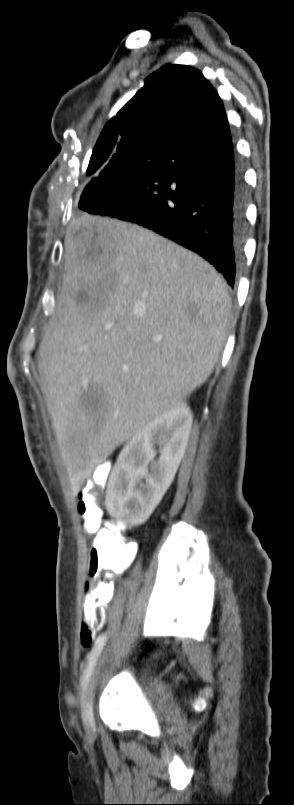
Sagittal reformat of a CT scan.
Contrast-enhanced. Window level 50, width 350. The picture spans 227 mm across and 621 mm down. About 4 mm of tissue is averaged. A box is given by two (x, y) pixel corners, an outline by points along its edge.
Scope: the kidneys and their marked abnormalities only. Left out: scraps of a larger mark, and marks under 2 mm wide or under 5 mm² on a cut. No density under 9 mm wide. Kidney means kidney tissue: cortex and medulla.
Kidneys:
Right kidney tissue: outline (177, 405) (185, 405) (188, 407) (192, 414) (192, 421) (184, 453) (182, 459) (177, 466) (174, 473) (175, 476) (162, 499) (142, 525) (132, 527) (121, 524) (113, 517) (106, 506) (109, 478) (115, 467) (117, 457) (137, 432) (175, 408).
No focal abnormality is marked in the right kidney on this image.